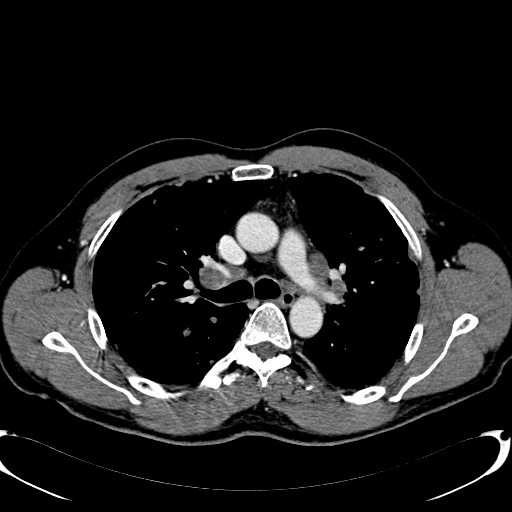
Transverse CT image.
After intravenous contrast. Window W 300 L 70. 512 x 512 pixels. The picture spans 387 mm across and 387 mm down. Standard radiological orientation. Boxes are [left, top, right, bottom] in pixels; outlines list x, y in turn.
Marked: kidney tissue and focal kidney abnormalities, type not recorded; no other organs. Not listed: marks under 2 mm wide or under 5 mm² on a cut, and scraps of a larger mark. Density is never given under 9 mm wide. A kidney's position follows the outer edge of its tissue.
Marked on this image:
This slice is about 15 cm above the level of the kidney and shows no kidney.